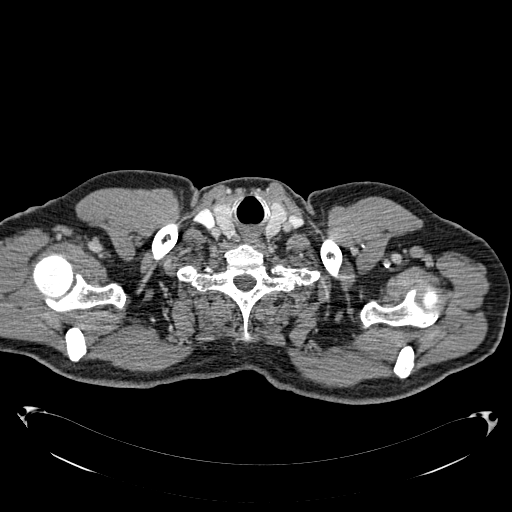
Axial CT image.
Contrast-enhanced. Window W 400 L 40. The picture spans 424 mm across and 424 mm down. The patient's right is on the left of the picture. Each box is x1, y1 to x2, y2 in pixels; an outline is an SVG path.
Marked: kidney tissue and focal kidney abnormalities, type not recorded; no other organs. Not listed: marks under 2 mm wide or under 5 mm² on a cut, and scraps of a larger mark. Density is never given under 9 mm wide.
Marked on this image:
This slice is roughly 28 cm above the level of the kidney and shows no kidney.